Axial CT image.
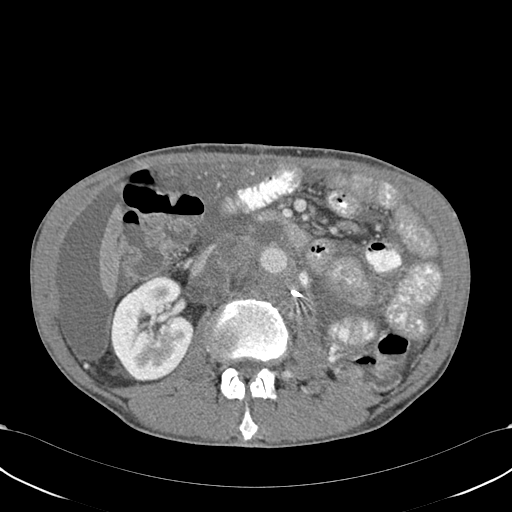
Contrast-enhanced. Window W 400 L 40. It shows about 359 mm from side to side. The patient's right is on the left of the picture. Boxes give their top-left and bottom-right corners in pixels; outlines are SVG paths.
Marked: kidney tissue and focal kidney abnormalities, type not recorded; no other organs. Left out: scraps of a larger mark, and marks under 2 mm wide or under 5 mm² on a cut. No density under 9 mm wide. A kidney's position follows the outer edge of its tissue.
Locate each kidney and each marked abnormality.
The right renal parenchyma is at x1=110 y1=275 x2=195 y2=383, at the level of its interpolar region. There is no left kidney.
No focal abnormality is marked in the right kidney on this image.